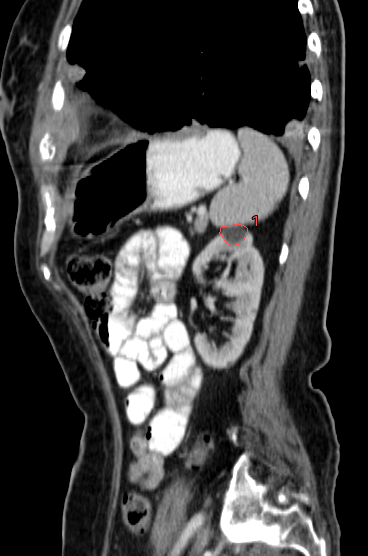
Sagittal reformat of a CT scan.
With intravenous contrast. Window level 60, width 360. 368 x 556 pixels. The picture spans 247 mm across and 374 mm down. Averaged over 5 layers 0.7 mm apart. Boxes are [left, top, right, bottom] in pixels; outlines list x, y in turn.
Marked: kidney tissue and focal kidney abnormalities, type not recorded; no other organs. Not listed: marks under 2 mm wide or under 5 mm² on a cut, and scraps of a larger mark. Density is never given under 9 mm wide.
Left kidney tissue: outline [247, 231, 252, 236, 253, 246, 259, 253, 264, 264, 264, 277, 258, 308, 253, 312, 255, 314, 255, 319, 252, 332, 240, 357, 235, 362, 230, 363, 224, 369, 214, 369, 207, 366, 200, 357, 195, 347, 195, 336, 199, 332, 202, 332, 207, 335, 215, 344, 219, 346, 227, 340, 231, 333, 235, 316, 232, 310, 232, 300, 223, 292, 223, 288, 225, 282, 235, 275, 237, 263, 234, 260, 232, 260, 228, 254, 216, 257, 209, 263, 207, 269, 204, 271, 203, 276, 200, 279, 197, 279, 194, 275, 194, 264, 197, 260, 197, 257, 218, 235, 223, 235, 229, 243, 234, 244, 239, 243, 243, 239].
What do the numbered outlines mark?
1. 17 x 12 mm lesion of the left kidney, upper third, attenuation near 0 HU, near water density, lower than the kidney tissue beside it (about 105 HU).
Marked but not outlined on the picture:
Left renal lesion, at [226, 361, 233, 368]; smaller than 5 mm in this plane.
Lesion of the left kidney, at [251, 308, 258, 315]; smaller than 5 mm in this plane.